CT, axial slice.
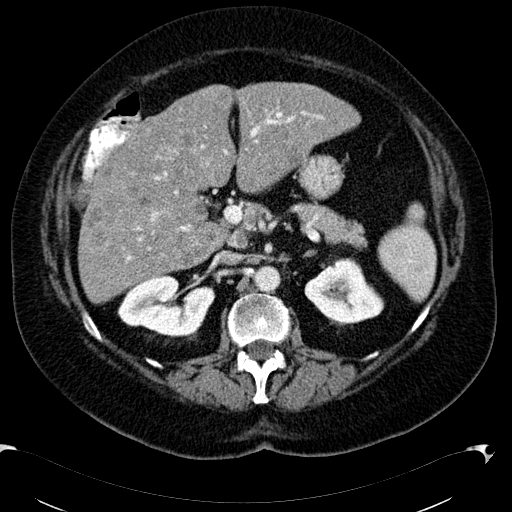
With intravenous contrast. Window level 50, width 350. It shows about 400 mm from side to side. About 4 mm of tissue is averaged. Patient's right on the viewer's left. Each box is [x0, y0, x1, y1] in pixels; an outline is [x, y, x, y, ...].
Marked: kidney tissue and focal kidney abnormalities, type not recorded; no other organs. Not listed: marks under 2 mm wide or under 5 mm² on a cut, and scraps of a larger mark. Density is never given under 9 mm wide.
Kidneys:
The right renal parenchyma is at [116, 276, 216, 337], at the level of its middle third. Left kidney [303, 258, 385, 326].
Left renal focal lesion, at [330, 263, 336, 268]; smaller than 5 mm in this plane.
The right kidney shows no marked focal lesion here.